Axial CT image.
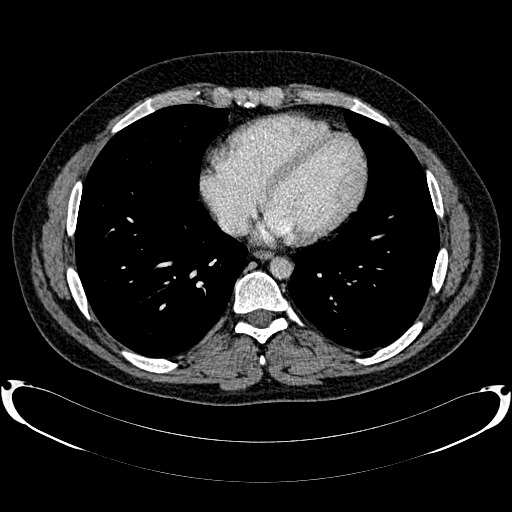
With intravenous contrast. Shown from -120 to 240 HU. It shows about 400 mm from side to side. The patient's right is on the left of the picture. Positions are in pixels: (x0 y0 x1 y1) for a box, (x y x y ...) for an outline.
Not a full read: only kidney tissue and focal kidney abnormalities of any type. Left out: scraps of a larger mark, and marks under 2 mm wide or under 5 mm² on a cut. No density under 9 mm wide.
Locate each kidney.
This slice is about 11 cm above the level of the kidneys and shows no kidney.
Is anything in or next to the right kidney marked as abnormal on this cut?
No.
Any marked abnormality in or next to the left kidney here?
No.